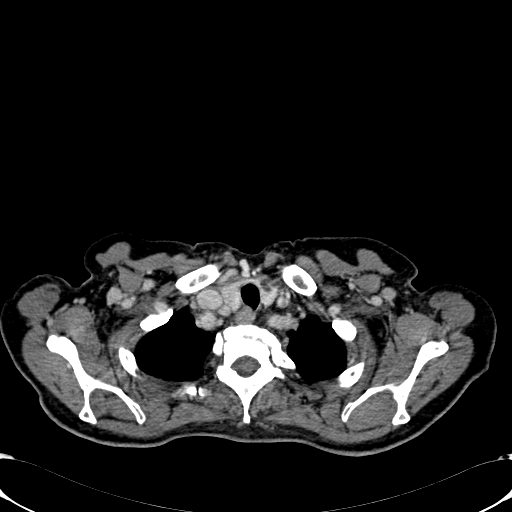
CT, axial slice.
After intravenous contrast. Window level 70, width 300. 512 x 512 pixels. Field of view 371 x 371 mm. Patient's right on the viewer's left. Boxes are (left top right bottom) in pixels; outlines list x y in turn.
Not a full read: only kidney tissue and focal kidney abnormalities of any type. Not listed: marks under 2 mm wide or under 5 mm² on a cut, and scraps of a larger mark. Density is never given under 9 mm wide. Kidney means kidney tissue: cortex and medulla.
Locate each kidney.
No kidney is on this slice, which lies about 27 cm above the level of the kidneys.
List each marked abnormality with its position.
None.